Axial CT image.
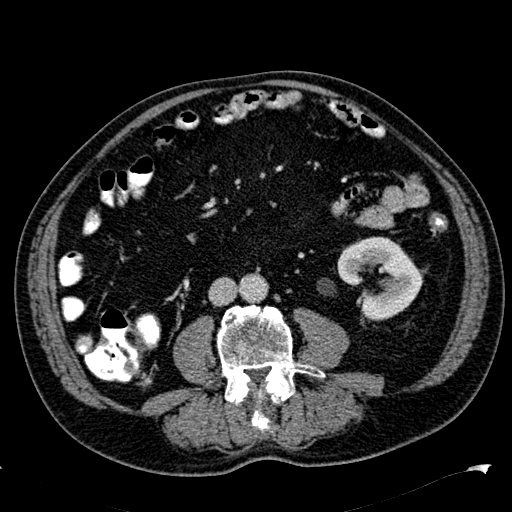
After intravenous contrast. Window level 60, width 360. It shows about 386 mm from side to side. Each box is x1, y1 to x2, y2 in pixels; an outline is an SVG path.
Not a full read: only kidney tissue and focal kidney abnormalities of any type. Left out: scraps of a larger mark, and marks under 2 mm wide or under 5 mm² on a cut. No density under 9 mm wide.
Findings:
There is no right kidney. Left kidney tissue: outline M371 237H385L393 241L394 243L398 244L413 261L415 266L418 268L420 275L422 276V287L420 288L418 294L416 295L414 301L401 313L396 314L393 317L387 318L386 320H369L362 312L361 299L362 293L378 294L385 291L386 281L390 279L391 277L388 273L379 271L382 265H364L362 271L358 273V275L361 277V283L357 285L346 283L342 280L340 273L338 272V260L340 259L342 252L350 245L357 243L361 240L370 239Z.
The left kidney shows no marked focal lesion here.